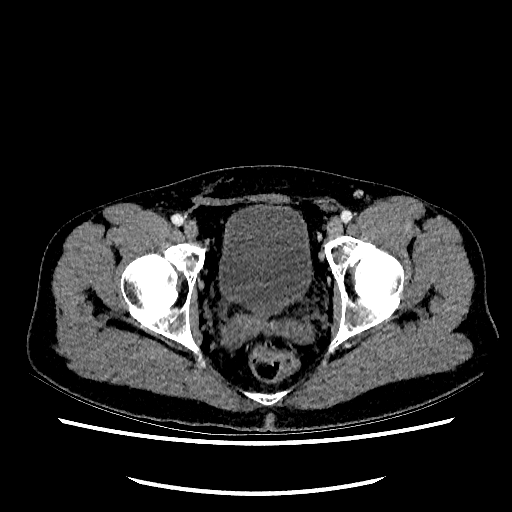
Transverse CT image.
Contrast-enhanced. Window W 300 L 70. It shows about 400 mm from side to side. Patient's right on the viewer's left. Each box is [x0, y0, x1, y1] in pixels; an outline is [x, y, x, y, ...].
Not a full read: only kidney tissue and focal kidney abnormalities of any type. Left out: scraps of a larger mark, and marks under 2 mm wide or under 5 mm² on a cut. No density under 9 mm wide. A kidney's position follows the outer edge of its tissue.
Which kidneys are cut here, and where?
The slice lies below the level of the kidneys, by about 17 cm; no kidney tissue is cut.
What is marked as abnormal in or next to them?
None.